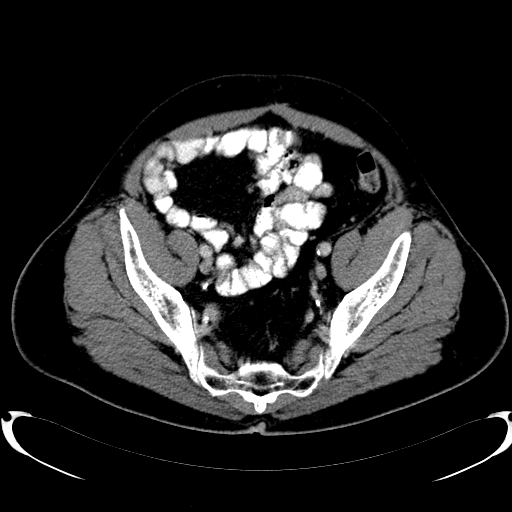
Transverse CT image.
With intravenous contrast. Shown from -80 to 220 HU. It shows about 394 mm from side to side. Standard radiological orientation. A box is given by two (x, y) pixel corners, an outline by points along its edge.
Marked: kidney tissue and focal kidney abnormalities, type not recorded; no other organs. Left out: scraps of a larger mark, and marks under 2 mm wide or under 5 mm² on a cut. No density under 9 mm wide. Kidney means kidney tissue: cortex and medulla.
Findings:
No kidney is on this slice, which lies roughly 11 cm below the level of the kidneys.